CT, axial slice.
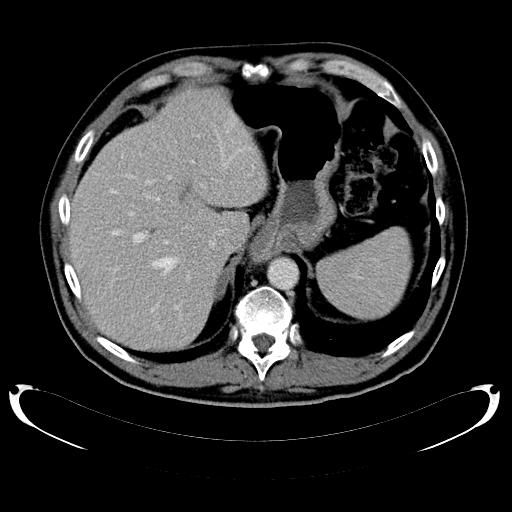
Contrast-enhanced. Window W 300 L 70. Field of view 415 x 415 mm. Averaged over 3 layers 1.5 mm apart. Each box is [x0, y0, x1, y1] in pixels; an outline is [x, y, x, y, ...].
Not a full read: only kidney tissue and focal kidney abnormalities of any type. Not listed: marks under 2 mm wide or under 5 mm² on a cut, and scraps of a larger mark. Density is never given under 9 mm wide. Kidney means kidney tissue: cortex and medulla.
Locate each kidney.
This slice is about 4 cm above the level of the kidneys and shows no kidney.
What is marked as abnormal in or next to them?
None.